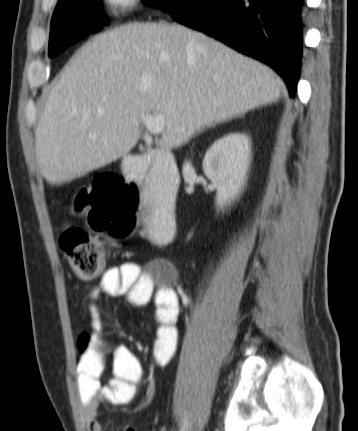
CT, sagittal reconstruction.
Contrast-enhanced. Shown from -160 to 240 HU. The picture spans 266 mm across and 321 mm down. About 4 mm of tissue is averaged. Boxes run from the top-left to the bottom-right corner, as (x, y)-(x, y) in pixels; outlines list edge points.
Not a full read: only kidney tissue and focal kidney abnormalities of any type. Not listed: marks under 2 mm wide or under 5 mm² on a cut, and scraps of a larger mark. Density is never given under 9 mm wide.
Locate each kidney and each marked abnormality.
Right kidney tissue: (201, 130)-(253, 212).
The right kidney shows no marked focal lesion here.